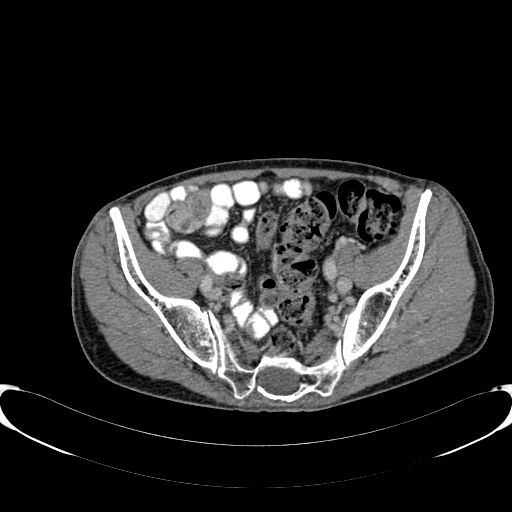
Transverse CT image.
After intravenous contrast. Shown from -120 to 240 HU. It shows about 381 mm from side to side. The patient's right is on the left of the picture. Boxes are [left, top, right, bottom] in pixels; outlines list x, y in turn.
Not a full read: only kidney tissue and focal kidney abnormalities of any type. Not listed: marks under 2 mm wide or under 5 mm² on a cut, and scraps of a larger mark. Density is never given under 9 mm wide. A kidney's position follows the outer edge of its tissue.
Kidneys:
This slice is about 7 cm below the level of the kidneys and shows no kidney.